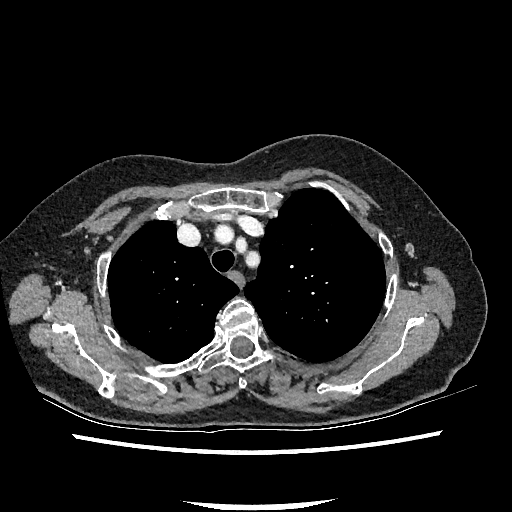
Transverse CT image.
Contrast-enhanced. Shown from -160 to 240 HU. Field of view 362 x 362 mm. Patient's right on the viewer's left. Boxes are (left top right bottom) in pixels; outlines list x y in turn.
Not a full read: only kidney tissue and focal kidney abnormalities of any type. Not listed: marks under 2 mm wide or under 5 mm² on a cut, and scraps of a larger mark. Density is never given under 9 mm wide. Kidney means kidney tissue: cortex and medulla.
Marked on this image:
The slice lies above the level of the kidneys, by roughly 22 cm; no kidney tissue is cut.